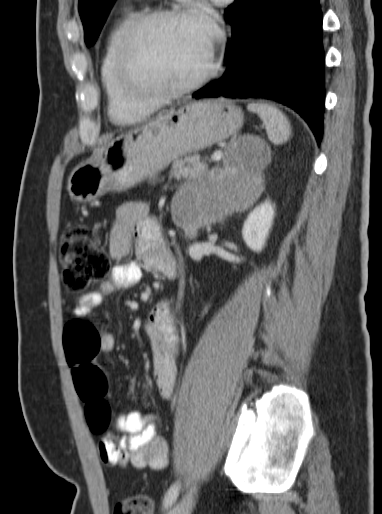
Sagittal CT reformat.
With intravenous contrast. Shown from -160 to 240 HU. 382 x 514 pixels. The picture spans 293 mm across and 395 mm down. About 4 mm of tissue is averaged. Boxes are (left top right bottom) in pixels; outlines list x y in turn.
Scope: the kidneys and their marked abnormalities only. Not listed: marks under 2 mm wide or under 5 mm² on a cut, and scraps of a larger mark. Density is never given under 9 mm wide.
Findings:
Left kidney tissue: outline (268 200 273 204 274 207 273 223 263 249 260 251 253 251 244 242 243 226 251 211).
The left kidney shows no marked abnormality here.